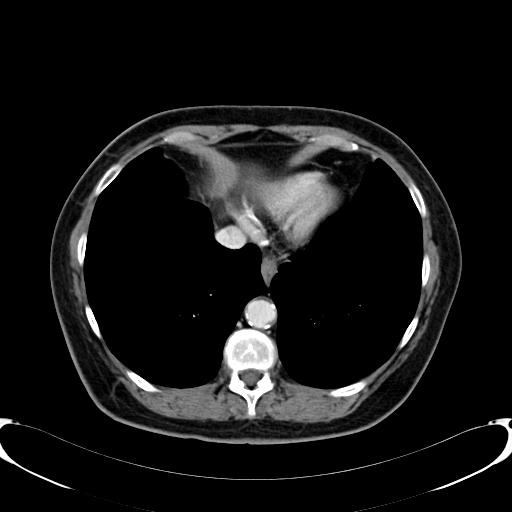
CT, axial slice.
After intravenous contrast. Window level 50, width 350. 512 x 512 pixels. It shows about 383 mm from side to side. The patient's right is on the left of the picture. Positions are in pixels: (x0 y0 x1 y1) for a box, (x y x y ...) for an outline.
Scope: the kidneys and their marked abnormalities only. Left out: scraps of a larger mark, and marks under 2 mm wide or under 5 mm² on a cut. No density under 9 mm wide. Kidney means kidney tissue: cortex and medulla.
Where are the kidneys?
No kidney is on this slice, which lies about 6 cm above the level of the kidneys.
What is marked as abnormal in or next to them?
None.